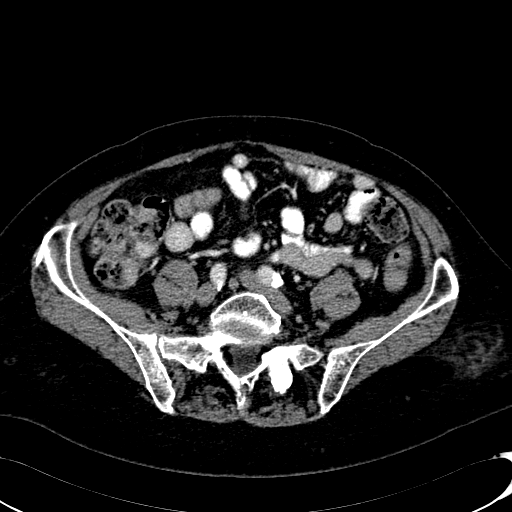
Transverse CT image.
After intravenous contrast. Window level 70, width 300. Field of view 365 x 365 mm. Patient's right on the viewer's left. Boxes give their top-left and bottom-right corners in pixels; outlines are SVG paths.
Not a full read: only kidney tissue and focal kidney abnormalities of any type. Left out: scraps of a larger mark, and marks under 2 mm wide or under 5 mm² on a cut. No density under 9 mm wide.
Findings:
The slice lies below the level of the kidneys, by roughly 3 cm; no kidney tissue is cut.